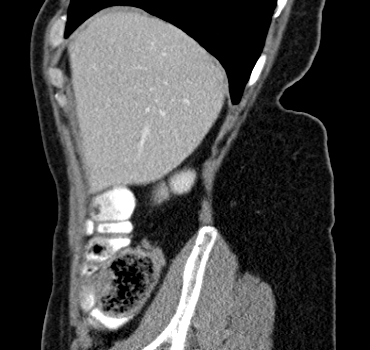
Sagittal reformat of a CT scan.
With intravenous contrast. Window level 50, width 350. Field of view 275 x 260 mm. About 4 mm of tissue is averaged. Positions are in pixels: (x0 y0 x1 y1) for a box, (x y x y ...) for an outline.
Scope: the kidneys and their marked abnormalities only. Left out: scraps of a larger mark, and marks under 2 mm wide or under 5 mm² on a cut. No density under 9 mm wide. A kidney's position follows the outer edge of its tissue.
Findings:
The right renal parenchyma is at (168 169 196 195).
No focal abnormality is recorded in the right kidney on this cut.